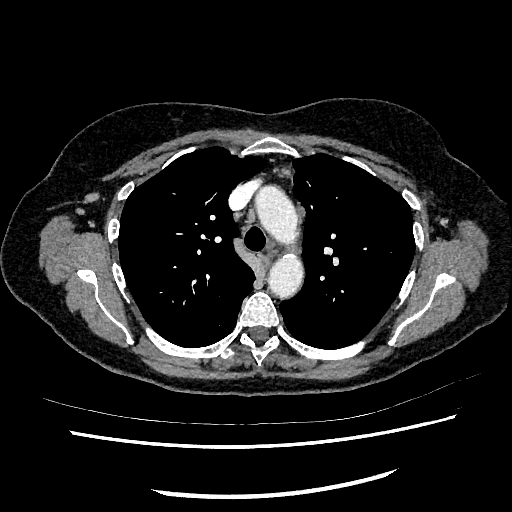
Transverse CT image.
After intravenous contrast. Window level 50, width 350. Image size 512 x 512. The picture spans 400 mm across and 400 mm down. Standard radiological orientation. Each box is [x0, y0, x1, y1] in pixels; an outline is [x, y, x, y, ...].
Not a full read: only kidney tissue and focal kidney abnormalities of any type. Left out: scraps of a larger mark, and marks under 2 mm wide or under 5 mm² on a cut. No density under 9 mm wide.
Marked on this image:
The slice lies above the level of the kidneys, by roughly 16 cm; no kidney tissue is cut.